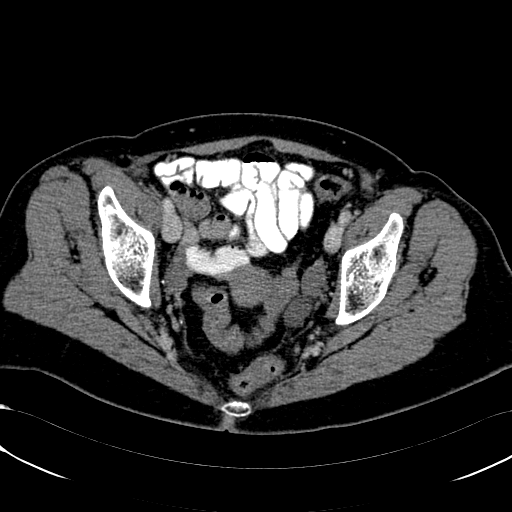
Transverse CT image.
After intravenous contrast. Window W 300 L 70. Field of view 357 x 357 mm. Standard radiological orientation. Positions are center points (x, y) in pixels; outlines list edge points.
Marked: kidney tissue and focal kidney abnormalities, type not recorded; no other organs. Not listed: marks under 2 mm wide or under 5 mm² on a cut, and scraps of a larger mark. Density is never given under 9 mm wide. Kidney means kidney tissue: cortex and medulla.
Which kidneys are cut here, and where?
The slice lies below the level of the kidneys, by roughly 10 cm; no kidney tissue is cut.
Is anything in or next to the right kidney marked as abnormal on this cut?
No.
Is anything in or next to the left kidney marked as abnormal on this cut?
No.